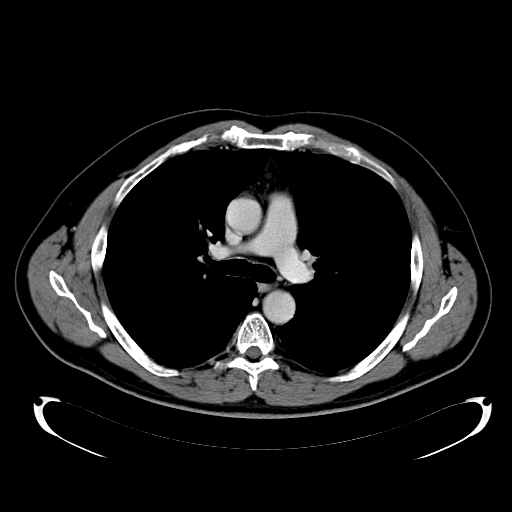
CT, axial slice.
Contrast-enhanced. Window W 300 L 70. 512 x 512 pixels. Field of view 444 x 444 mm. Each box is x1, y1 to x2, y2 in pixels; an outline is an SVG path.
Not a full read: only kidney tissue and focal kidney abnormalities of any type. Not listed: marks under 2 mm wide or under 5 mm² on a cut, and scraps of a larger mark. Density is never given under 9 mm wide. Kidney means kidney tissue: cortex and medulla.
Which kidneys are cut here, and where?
This slice is roughly 18 cm above the level of the kidneys and shows no kidney.
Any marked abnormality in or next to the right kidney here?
No.
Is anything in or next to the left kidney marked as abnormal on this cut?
No.